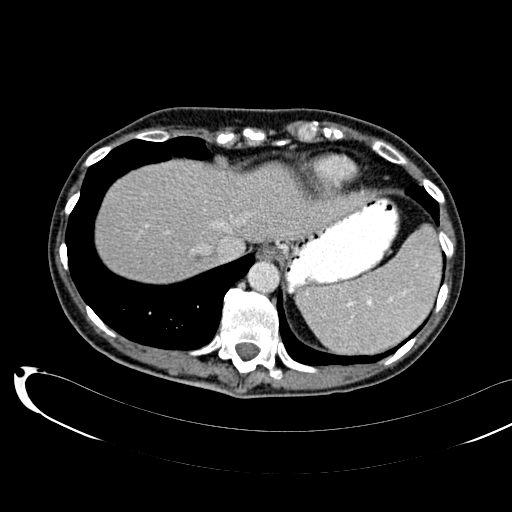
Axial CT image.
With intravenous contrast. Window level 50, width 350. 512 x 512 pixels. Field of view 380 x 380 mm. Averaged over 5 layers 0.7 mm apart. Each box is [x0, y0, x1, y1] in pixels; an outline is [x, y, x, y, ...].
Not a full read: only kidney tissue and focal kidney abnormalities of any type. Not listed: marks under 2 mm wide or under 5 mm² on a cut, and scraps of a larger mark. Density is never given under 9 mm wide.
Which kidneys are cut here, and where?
The slice lies above the level of the kidneys, by less than 3 cm; no kidney tissue is cut.
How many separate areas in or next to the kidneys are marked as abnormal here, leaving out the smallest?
None.